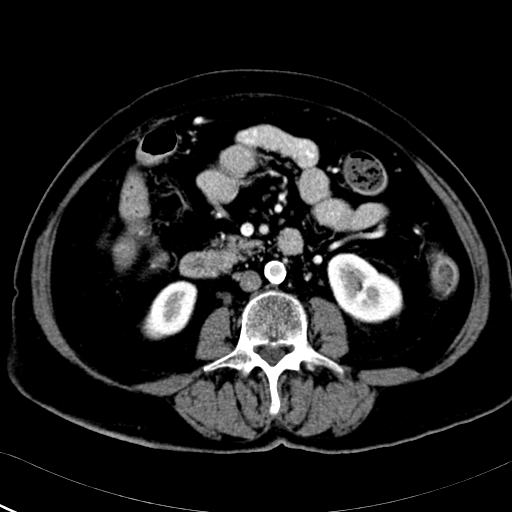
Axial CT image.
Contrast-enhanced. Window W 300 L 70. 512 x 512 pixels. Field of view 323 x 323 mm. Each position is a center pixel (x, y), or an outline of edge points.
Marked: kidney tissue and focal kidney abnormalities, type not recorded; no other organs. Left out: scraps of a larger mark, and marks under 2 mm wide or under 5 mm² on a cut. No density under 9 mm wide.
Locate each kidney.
Right kidney tissue: outline (179, 281) (189, 282) (187, 283) (191, 285) (196, 291) (195, 303) (188, 323) (183, 329) (177, 333) (165, 334) (157, 337) (151, 336) (145, 325) (152, 311) (155, 300) (164, 290) (170, 287) (168, 285); the slice crosses its lower pole. Left kidney tissue: outline (342, 253) (352, 253) (358, 256) (359, 259) (371, 265) (381, 275) (388, 278) (397, 287) (399, 291) (400, 301) (395, 312) (381, 320) (368, 321) (358, 318) (354, 314) (347, 311) (340, 304) (333, 289) (333, 286) (330, 282) (330, 278) (328, 275) (328, 265) (329, 266) (330, 263) (336, 259) (334, 257), cut through its lower pole.
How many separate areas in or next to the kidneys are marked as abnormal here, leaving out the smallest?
None.
No focal abnormality is marked in either kidney on this image.